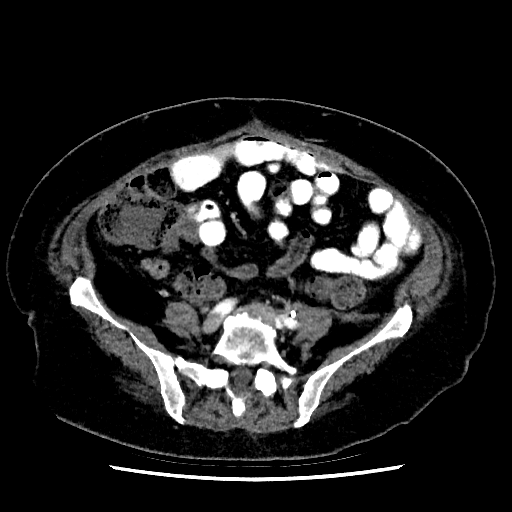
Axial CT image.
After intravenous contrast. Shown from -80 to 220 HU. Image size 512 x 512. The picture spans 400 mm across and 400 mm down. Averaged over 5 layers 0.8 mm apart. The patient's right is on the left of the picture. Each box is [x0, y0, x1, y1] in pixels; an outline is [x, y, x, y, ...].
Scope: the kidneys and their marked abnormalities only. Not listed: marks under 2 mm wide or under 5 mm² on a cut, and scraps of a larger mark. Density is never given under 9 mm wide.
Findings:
No kidney is on this slice, which lies about 4 cm below the level of the kidneys.